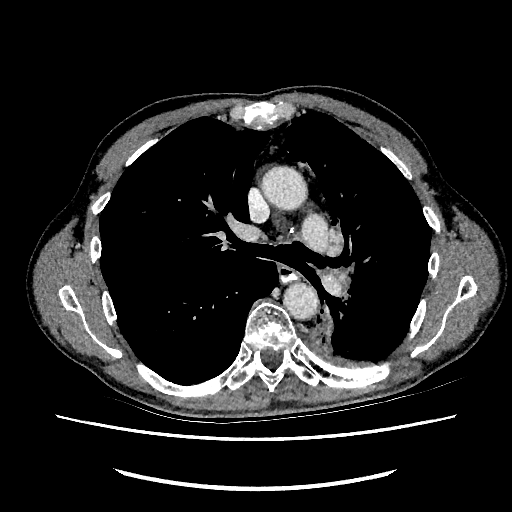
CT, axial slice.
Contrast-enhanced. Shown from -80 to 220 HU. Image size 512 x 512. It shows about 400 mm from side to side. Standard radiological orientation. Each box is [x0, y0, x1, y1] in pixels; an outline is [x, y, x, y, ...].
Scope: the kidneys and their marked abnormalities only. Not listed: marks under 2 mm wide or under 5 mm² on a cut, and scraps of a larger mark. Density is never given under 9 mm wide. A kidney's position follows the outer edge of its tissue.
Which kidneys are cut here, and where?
No kidney is on this slice, which lies roughly 16 cm above the level of the kidneys.
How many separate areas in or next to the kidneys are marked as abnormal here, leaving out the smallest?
None.